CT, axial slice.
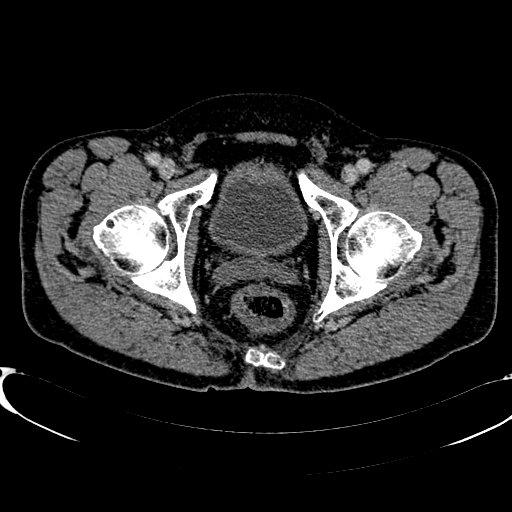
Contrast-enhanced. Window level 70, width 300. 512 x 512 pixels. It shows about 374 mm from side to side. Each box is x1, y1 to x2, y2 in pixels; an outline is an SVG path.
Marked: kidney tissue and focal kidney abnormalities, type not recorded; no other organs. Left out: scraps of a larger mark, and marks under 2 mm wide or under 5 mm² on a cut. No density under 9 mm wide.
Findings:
This slice is roughly 19 cm below the level of the kidneys and shows no kidney.